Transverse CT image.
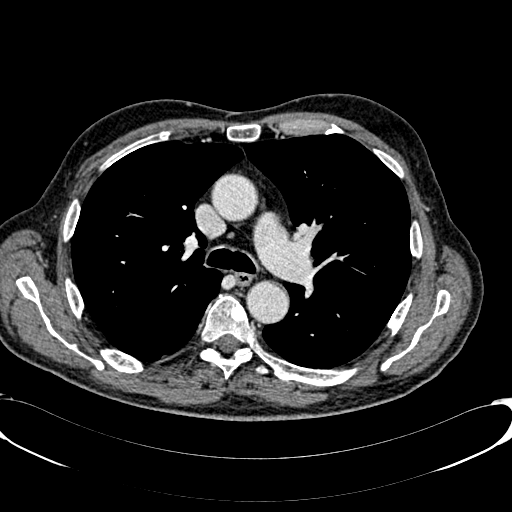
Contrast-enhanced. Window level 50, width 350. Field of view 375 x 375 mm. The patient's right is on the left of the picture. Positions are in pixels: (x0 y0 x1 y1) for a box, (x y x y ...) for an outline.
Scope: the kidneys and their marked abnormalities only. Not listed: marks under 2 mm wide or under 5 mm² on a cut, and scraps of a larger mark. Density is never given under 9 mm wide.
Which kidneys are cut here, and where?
No kidney is on this slice, which lies about 17 cm above the level of the kidneys.
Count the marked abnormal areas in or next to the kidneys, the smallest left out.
None.